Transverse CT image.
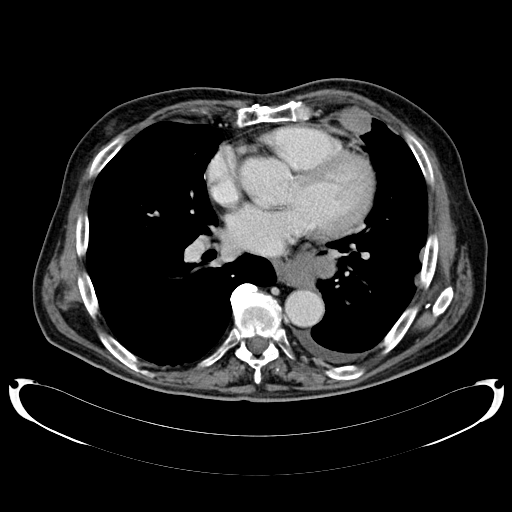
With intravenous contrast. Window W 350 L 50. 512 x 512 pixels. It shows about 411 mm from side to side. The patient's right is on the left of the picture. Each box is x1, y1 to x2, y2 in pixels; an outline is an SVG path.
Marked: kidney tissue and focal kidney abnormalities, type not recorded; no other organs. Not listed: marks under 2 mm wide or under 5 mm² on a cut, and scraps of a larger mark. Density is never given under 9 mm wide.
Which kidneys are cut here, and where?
This slice is roughly 12 cm above the level of the kidneys and shows no kidney.
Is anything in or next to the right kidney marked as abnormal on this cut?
No.
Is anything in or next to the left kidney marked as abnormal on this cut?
No.